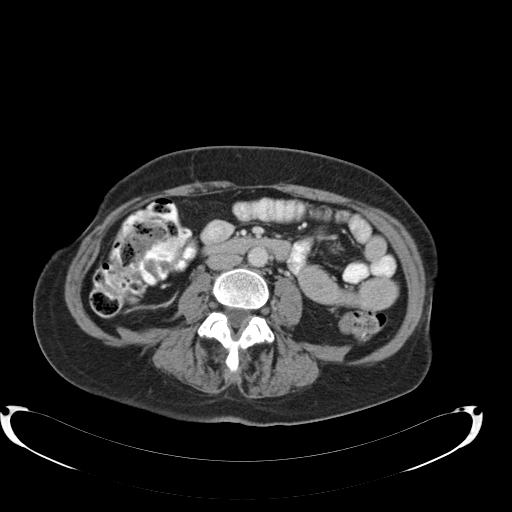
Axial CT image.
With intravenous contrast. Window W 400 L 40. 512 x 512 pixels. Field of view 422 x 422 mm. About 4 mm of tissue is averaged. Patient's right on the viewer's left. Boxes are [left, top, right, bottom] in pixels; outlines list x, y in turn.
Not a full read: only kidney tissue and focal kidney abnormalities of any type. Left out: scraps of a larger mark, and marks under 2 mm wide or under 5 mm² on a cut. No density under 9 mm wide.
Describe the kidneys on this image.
The slice lies below the level of the kidneys, by less than 3 cm; no kidney tissue is cut.